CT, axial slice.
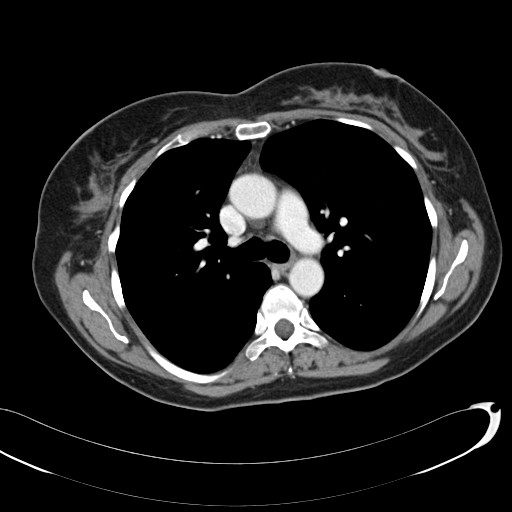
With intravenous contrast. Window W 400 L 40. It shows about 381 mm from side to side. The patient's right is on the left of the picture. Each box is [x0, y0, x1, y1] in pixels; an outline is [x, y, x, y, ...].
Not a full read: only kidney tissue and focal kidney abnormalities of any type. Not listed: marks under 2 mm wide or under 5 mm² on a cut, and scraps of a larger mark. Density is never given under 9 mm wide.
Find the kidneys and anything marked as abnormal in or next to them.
The slice lies above the level of the kidneys, by roughly 18 cm; no kidney tissue is cut.